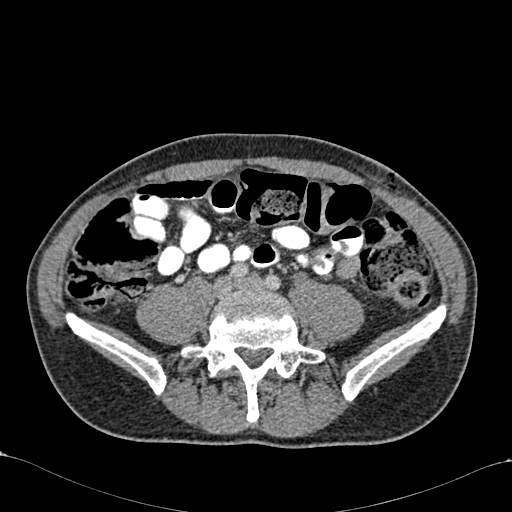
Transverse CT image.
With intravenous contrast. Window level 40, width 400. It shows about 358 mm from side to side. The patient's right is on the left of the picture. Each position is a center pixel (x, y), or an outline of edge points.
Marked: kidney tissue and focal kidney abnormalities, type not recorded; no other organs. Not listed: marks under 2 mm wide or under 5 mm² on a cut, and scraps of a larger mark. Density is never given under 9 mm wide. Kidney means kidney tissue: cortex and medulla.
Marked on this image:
No kidney is on this slice, which lies about 3 cm below the level of the kidney.